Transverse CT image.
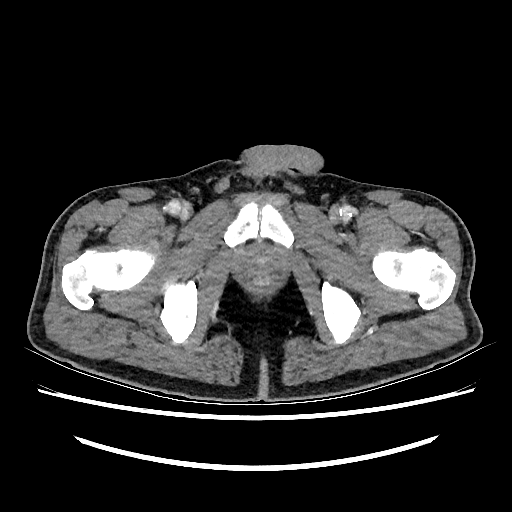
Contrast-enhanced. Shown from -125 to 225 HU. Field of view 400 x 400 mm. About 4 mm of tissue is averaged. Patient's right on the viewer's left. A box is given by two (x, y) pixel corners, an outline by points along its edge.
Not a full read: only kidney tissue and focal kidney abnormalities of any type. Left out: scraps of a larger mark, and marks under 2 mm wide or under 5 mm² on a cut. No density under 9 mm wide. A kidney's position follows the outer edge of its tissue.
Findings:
No kidney is on this slice, which lies roughly 20 cm below the level of the kidneys.